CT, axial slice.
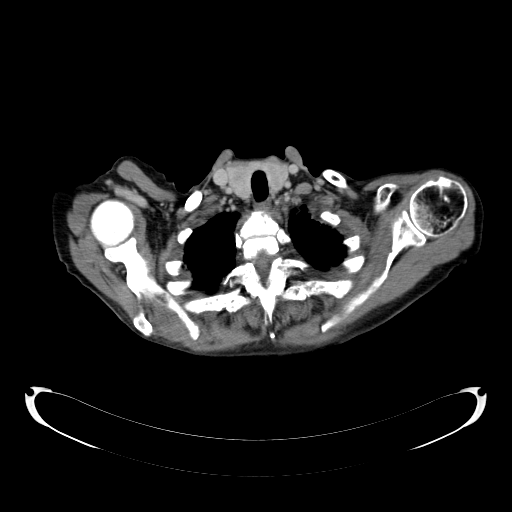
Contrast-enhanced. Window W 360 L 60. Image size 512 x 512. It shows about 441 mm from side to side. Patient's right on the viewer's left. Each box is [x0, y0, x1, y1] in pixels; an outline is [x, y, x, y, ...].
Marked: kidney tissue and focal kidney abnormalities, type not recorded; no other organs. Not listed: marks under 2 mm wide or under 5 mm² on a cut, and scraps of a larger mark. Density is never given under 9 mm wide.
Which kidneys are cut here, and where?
No kidney is on this slice, which lies roughly 21 cm above the level of the kidneys.
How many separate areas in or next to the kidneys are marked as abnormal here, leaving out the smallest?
None.